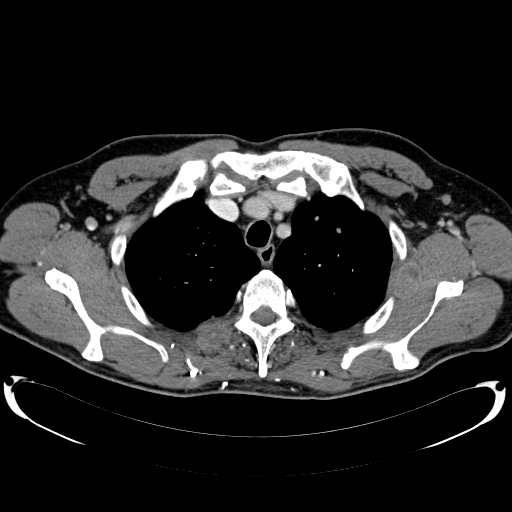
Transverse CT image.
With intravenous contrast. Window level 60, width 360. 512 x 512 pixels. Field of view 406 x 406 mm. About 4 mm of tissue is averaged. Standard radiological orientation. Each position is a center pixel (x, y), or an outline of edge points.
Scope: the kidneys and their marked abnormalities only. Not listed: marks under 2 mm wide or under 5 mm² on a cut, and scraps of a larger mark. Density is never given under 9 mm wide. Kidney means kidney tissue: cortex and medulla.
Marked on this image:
This slice is about 25 cm above the level of the kidneys and shows no kidney.